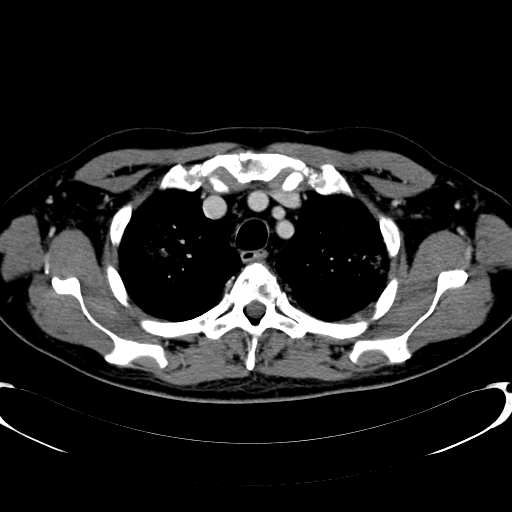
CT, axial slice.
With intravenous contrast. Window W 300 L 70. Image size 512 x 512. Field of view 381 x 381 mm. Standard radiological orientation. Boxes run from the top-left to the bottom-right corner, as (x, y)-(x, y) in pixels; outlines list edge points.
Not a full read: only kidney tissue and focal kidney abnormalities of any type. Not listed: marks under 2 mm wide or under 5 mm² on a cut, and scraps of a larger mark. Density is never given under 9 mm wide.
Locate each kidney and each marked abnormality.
No kidney is on this slice, which lies about 19 cm above the level of the kidneys.